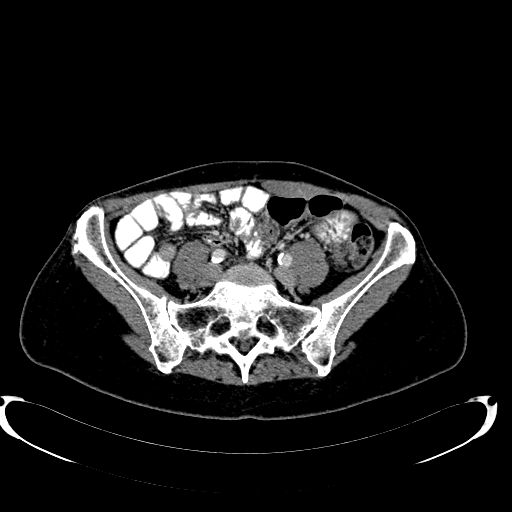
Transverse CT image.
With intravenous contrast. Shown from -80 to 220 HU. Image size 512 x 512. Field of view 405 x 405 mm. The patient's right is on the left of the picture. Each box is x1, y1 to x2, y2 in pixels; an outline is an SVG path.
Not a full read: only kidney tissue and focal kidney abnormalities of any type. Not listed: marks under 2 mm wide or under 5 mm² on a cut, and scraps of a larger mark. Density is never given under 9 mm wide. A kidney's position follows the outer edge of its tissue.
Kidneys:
This slice is about 7 cm below the level of the kidney and shows no kidney.